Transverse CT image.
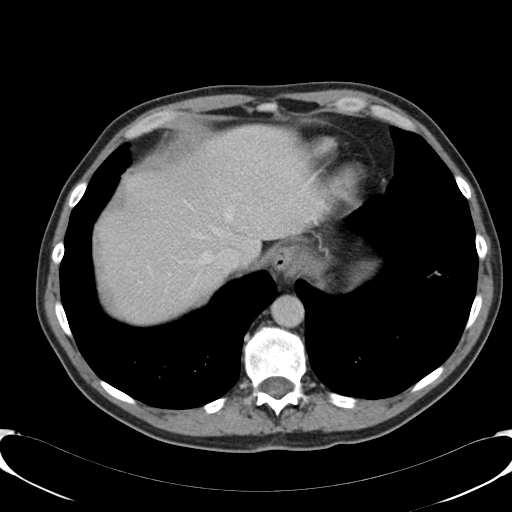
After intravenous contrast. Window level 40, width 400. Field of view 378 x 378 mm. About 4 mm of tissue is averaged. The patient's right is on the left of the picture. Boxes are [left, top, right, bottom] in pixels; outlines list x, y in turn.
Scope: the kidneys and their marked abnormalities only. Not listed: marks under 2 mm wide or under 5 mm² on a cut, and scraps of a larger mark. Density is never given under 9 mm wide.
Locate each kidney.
This slice is about 5 cm above the level of the kidney and shows no kidney.
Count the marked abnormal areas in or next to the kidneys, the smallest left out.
None.